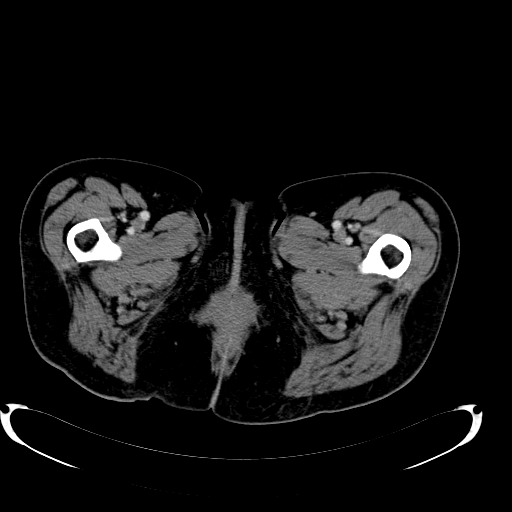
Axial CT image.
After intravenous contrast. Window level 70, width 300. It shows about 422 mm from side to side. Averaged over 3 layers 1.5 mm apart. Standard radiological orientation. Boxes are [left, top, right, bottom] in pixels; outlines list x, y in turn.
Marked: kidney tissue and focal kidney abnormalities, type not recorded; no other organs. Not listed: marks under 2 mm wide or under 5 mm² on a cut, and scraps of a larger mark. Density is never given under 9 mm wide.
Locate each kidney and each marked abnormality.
No kidney is on this slice, which lies roughly 26 cm below the level of the kidneys.